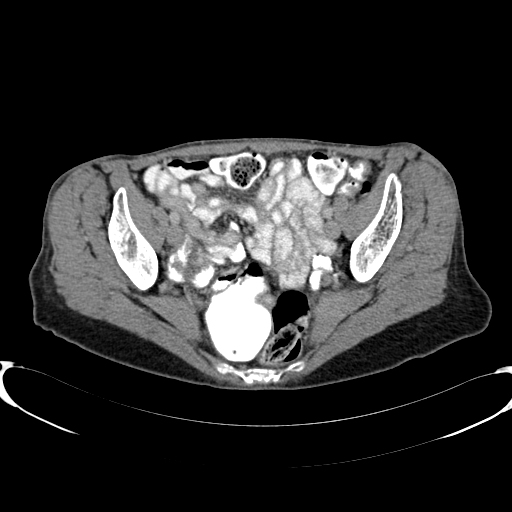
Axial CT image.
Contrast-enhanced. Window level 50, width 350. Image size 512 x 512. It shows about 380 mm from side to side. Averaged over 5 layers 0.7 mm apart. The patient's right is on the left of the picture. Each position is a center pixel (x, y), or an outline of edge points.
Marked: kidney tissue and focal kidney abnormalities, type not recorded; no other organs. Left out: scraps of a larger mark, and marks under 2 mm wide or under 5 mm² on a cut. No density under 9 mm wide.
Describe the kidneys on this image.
No kidney is on this slice, which lies about 10 cm below the level of the kidneys.